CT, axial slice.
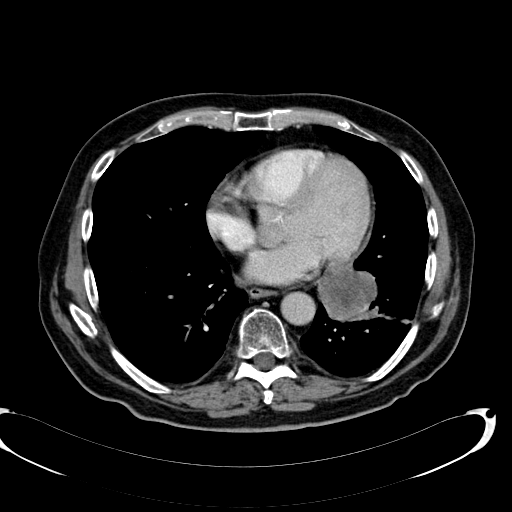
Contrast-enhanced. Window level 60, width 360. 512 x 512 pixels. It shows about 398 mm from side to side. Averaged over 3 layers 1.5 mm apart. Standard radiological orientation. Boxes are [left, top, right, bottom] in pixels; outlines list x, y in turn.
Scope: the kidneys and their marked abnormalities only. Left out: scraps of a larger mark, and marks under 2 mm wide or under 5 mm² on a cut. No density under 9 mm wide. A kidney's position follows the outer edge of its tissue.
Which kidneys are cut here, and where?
No kidney is on this slice, which lies about 10 cm above the level of the kidneys.
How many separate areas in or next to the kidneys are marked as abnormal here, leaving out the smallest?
None.